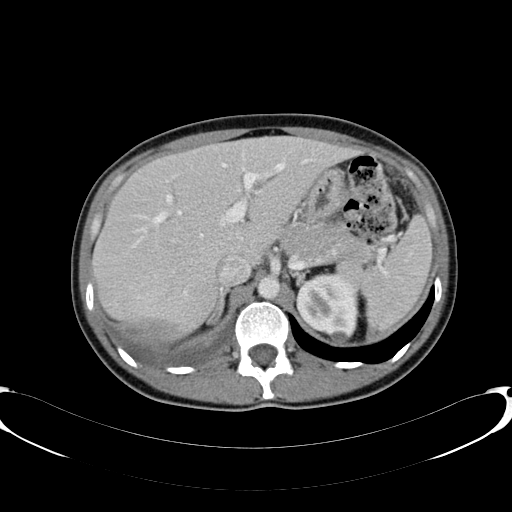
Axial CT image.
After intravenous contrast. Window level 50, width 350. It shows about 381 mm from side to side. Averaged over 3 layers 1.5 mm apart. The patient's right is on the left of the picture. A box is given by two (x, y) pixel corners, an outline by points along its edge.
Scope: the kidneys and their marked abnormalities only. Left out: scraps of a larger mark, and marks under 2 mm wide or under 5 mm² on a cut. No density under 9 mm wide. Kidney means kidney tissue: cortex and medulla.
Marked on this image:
The right kidney is not seen on this cut. Left kidney tissue: outline (319, 276) (335, 276) (342, 279) (350, 285) (356, 296) (357, 313) (354, 332) (348, 338) (347, 335) (342, 331) (334, 332) (331, 336) (323, 331) (315, 329) (304, 320) (302, 314) (298, 310) (297, 298) (300, 290) (309, 281).
| Finding and side | Description | Size on this cut | Attenuation | Position |
|---|---|---|---|---|
| focal abnormality, left kidney | - | 1.3 x 0.9 cm | about 25 HU inside, hypodense to the adjacent parenchyma (150 HU) | (330, 330)-(349, 344) |
| focal abnormality, left kidney | only its edge is cut here | - | - | (365, 326)-(388, 343) |